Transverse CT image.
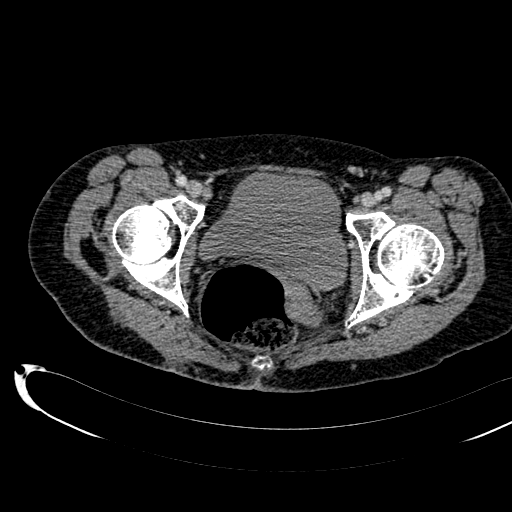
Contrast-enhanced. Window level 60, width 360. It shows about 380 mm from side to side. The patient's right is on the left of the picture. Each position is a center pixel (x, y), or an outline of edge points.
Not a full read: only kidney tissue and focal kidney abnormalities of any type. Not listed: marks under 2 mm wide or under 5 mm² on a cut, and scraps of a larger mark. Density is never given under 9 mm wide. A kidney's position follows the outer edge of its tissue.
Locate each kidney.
This slice is roughly 20 cm below the level of the kidneys and shows no kidney.
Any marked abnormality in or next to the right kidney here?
No.
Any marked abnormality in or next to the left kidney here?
No.